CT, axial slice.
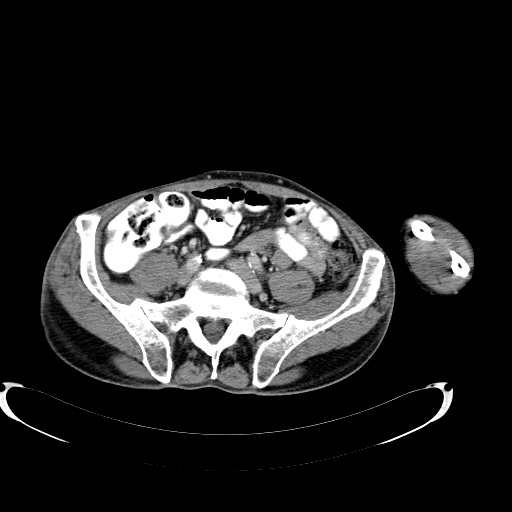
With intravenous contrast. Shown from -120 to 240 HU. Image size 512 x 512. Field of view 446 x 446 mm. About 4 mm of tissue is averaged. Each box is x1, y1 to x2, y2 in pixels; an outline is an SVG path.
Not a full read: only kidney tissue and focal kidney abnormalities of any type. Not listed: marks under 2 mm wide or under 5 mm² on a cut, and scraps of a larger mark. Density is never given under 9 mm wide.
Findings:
The slice lies below the level of the kidneys, by roughly 6 cm; no kidney tissue is cut.